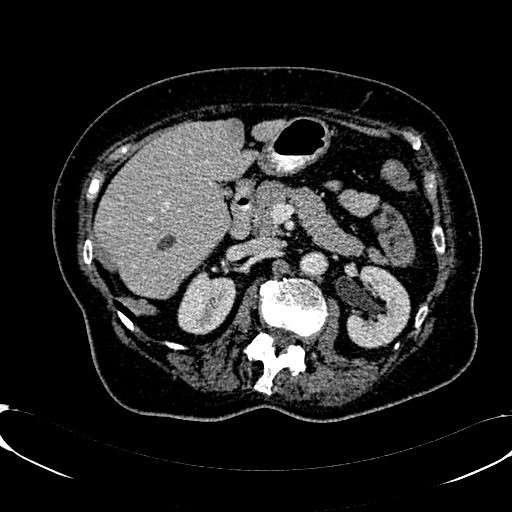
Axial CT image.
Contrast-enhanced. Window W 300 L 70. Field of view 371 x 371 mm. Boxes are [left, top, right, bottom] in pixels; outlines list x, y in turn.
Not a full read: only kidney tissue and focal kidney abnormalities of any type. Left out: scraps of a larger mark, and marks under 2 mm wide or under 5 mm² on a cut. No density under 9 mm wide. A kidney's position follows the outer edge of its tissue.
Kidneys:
Right kidney [176, 271, 238, 337]; the slice crosses its upper pole. The left renal parenchyma is at [344, 264, 413, 351]; the slice crosses its mid portion.
No focal abnormality is marked in either kidney on this image.